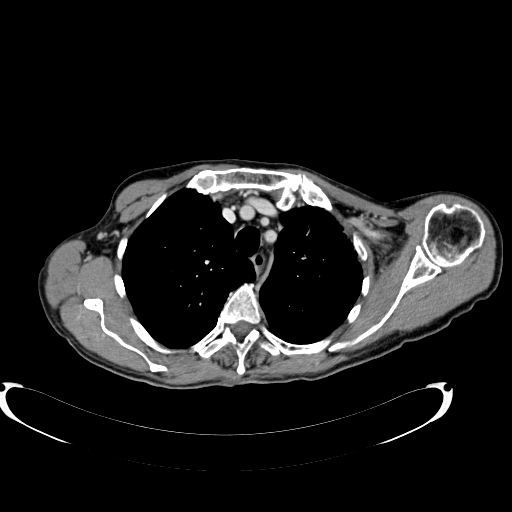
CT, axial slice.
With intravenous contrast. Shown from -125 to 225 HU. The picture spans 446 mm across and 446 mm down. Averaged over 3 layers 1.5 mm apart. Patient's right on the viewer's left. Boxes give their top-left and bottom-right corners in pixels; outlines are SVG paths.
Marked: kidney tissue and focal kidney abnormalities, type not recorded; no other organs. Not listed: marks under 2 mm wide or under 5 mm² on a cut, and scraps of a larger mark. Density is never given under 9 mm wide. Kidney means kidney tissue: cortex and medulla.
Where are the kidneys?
The slice lies above the level of the kidneys, by roughly 23 cm; no kidney tissue is cut.
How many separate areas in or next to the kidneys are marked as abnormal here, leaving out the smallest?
None.